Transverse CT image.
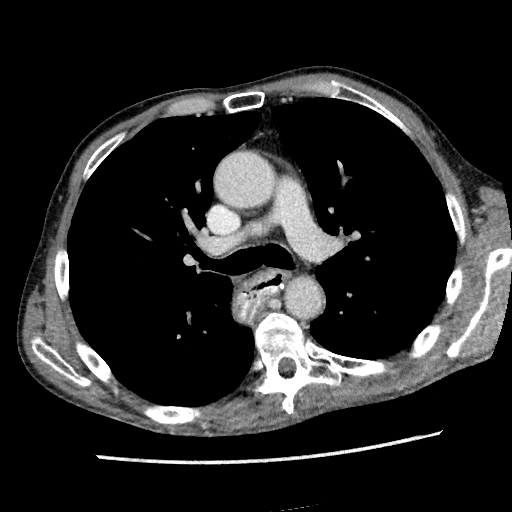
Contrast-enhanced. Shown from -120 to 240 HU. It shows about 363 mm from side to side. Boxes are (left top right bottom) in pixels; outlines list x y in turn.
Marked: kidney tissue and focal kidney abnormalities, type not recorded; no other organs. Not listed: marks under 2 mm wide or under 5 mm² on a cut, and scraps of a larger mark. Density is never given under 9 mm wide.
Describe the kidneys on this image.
This slice is about 12 cm above the level of the kidneys and shows no kidney.